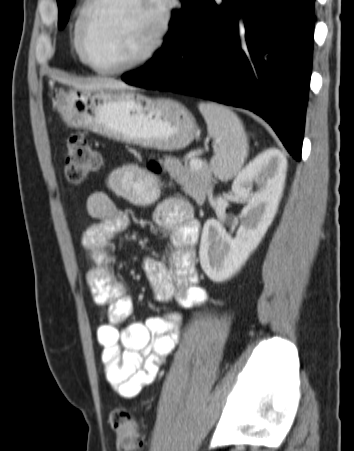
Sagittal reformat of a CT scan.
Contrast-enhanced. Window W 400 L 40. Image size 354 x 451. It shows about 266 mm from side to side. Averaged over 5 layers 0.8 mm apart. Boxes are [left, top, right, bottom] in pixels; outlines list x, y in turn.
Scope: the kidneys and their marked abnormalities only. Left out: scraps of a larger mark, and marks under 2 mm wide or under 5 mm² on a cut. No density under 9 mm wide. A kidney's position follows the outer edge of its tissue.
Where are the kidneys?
Left kidney tissue: outline [265, 148, 278, 148, 286, 155, 285, 183, 278, 208, 267, 231, 261, 238, 245, 265, 243, 267, 239, 267, 227, 279, 215, 282, 208, 277, 202, 268, 199, 260, 199, 248, 202, 228, 206, 220, 216, 219, 221, 222, 222, 226, 231, 238, 237, 236, 241, 214, 246, 203, 242, 199, 234, 198, 232, 190, 233, 180, 241, 169].
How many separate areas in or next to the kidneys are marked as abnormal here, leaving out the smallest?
None.
The left kidney shows no marked focal lesion here.